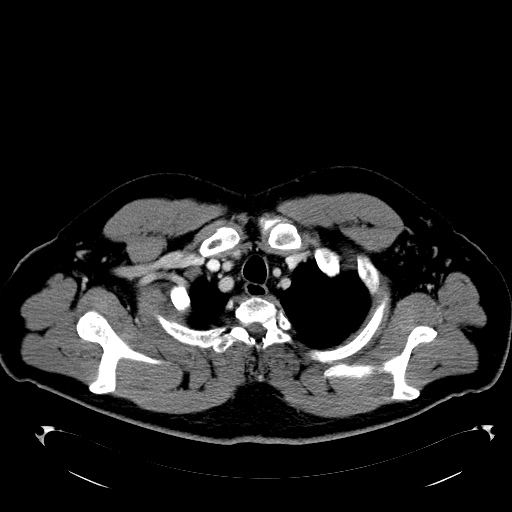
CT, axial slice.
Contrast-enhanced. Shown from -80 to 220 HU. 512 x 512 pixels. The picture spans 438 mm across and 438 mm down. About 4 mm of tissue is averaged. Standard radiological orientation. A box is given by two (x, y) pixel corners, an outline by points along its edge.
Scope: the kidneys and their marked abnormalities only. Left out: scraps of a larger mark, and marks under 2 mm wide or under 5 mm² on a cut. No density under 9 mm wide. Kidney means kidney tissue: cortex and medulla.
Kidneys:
No kidney is on this slice, which lies about 26 cm above the level of the kidneys.